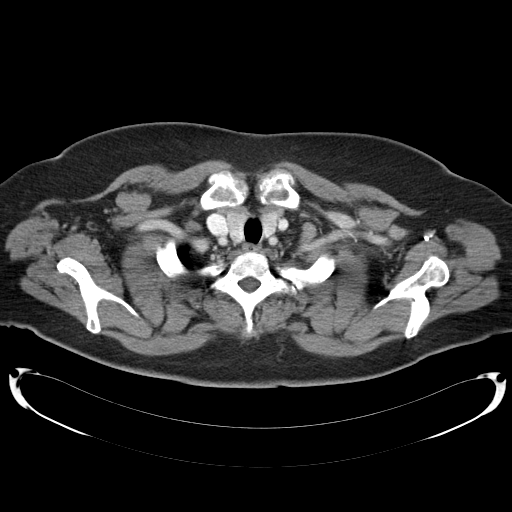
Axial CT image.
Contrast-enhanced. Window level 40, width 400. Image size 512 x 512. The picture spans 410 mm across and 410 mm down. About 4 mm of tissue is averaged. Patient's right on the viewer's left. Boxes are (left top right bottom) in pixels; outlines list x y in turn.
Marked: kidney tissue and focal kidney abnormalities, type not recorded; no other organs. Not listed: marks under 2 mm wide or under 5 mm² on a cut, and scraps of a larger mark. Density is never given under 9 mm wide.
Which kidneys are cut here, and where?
No kidney is on this slice, which lies roughly 31 cm above the level of the kidney.
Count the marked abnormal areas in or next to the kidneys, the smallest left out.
None.